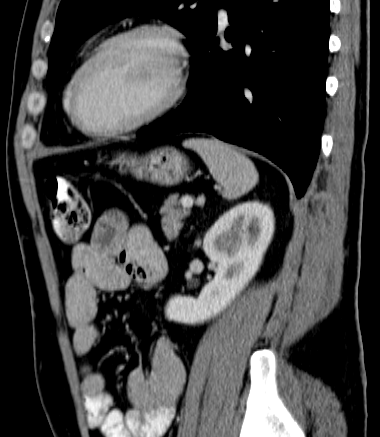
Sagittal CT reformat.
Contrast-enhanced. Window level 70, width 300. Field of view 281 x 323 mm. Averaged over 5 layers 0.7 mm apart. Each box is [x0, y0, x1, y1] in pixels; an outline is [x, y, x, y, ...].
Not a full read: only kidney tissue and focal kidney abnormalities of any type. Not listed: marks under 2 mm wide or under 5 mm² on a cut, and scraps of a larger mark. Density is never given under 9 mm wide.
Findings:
The left renal parenchyma is at [163, 199, 276, 326].
| Finding | Site and notes | Size | Density | Location |
|---|---|---|---|---|
| focal lesion, left kidney | posterior upper pole | 11 mm | mean about 30 HU, hypodense to the adjacent parenchyma (120 HU) | [246, 222, 261, 239] |